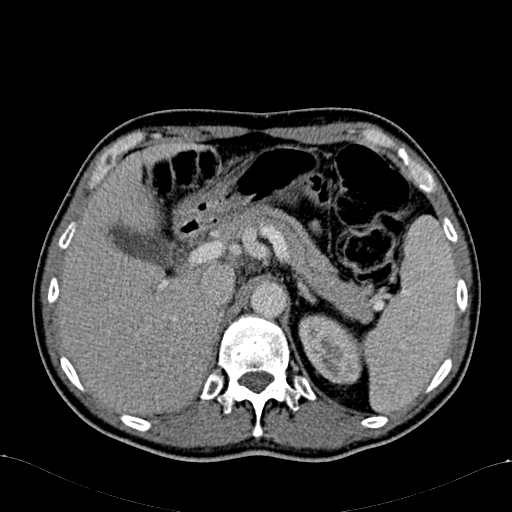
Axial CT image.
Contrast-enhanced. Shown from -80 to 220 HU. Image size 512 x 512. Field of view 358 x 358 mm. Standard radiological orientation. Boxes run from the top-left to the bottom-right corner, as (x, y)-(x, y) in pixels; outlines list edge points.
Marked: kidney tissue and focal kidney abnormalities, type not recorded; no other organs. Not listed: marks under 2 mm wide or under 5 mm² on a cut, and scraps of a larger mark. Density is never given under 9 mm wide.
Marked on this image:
No right kidney on this image. The left renal parenchyma is at (297, 314)-(362, 387), at the level of its upper pole.
No focal abnormality is marked in the left kidney on this image.